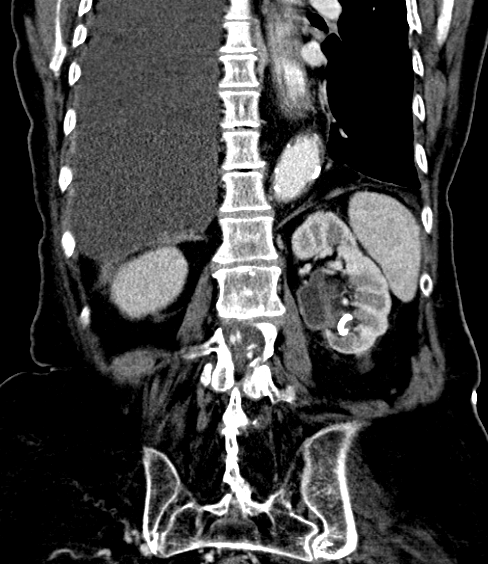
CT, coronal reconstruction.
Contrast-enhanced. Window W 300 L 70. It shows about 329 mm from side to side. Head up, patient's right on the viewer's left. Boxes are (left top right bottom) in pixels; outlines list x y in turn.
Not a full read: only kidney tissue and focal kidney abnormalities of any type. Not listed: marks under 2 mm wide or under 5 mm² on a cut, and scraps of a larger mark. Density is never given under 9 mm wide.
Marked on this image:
The right renal fossa holds no kidney. Left kidney tissue: outline (319 211 332 212 346 224 350 232 354 236 358 244 358 247 374 262 381 271 387 283 387 287 389 289 392 307 387 319 387 329 383 336 369 349 368 357 365 360 362 360 357 355 344 354 336 351 327 343 325 339 327 333 329 332 343 338 350 338 357 328 357 323 352 315 354 308 353 303 355 291 349 283 346 273 346 264 342 259 338 257 336 249 334 249 329 254 314 255 312 258 306 261 296 260 292 253 291 241 294 232 310 215).
11 by 8 mm abnormality of the left kidney, lower pole, at (355 359 374 373).